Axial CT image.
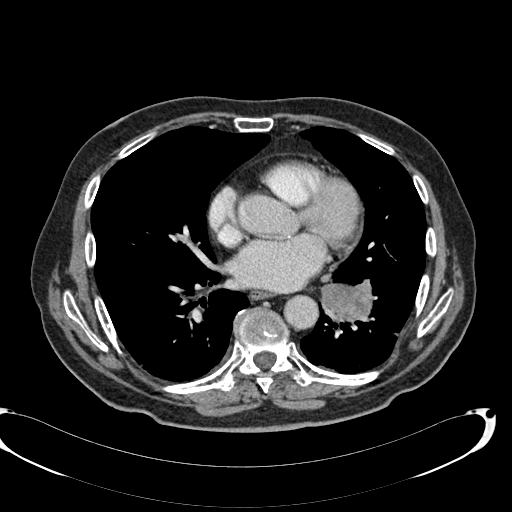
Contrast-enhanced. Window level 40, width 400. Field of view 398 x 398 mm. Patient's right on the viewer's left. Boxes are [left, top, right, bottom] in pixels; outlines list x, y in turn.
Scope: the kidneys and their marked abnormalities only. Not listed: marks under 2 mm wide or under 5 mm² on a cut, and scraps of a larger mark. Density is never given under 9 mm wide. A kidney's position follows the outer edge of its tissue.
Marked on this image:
No kidney is on this slice, which lies about 12 cm above the level of the kidneys.